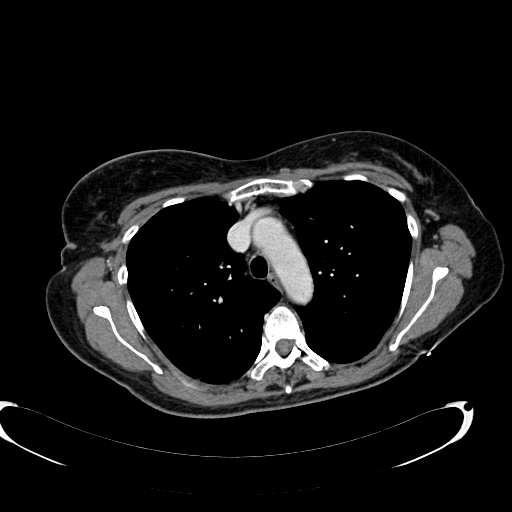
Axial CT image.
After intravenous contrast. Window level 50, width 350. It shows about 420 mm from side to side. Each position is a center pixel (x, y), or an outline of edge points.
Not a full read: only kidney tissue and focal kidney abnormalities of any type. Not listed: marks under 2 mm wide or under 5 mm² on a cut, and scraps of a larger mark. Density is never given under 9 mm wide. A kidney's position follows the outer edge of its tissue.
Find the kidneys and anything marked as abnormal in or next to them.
This slice is about 18 cm above the level of the kidneys and shows no kidney.